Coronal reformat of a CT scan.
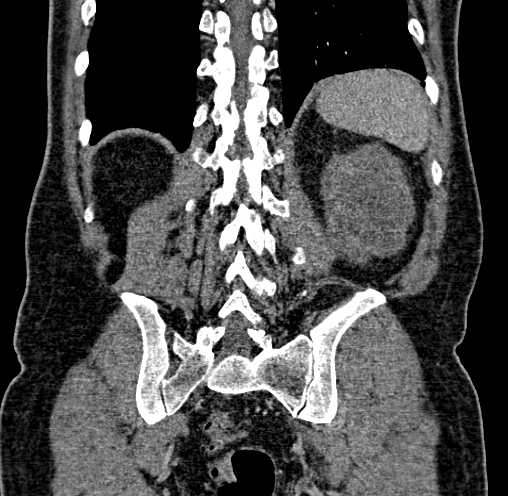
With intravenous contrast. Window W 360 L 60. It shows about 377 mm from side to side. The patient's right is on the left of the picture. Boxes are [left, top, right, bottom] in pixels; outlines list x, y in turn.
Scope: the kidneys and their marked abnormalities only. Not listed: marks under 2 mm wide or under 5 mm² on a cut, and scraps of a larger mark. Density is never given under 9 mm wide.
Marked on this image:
No right kidney on this image. Left kidney tissue: [320, 147, 413, 258].
No focal abnormality is marked in the left kidney on this image.